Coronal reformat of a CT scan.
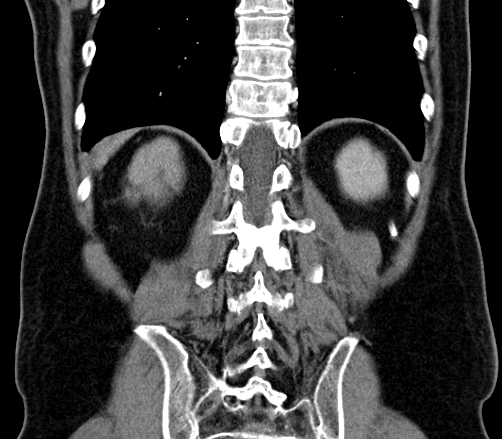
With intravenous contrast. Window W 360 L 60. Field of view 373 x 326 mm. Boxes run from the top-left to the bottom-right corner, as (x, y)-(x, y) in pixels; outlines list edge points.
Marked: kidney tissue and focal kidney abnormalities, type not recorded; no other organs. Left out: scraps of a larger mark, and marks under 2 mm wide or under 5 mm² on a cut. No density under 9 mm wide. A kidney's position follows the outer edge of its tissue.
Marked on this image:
Right kidney tissue: (124, 136)-(188, 206). Left kidney tissue: (334, 137)-(390, 202).
No focal abnormality is marked in either kidney on this image.